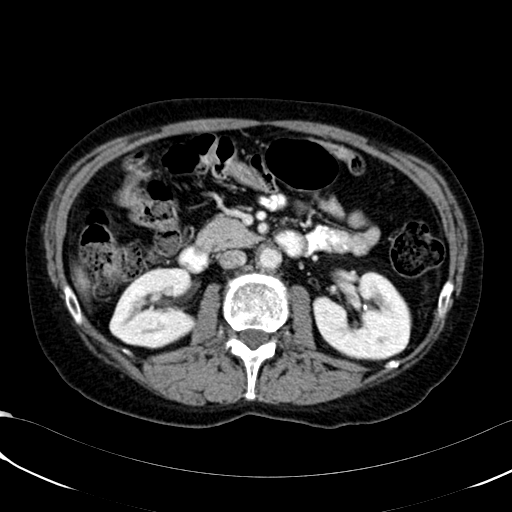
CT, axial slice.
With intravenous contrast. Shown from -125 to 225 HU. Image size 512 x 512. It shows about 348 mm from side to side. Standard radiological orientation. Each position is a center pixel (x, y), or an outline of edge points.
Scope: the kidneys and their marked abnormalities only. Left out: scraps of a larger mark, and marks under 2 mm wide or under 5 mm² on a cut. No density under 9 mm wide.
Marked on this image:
Right kidney tissue: outline (155, 269) (182, 269) (180, 270) (186, 272) (191, 280) (190, 287) (180, 296) (173, 296) (173, 289) (171, 286) (170, 288) (166, 288) (160, 291) (162, 292) (155, 291) (145, 299) (143, 309) (145, 311) (170, 309) (182, 311) (193, 318) (194, 328) (191, 332) (184, 334) (180, 338) (165, 346) (145, 347) (127, 343) (114, 335) (109, 329) (109, 323) (112, 314) (115, 311) (117, 303) (129, 286) (144, 273). Left kidney tissue: outline (364, 273) (376, 273) (389, 281) (394, 286) (409, 309) (411, 317) (411, 327) (410, 338) (407, 345) (400, 353) (390, 357) (383, 358) (387, 359) (350, 357) (343, 354) (324, 338) (320, 330) (318, 330) (318, 326) (316, 324) (313, 303) (319, 297) (328, 297) (347, 313) (349, 317) (349, 325) (352, 328) (356, 330) (362, 327) (363, 315) (366, 312) (373, 311) (377, 308) (374, 302) (371, 300) (364, 299) (361, 294) (361, 290) (359, 288) (359, 278) (360, 281) (361, 276), at the level of its mid portion.
No lesion is recorded in either kidney on this cut.